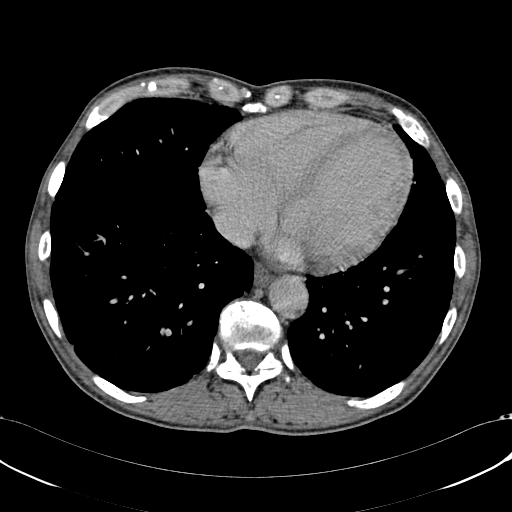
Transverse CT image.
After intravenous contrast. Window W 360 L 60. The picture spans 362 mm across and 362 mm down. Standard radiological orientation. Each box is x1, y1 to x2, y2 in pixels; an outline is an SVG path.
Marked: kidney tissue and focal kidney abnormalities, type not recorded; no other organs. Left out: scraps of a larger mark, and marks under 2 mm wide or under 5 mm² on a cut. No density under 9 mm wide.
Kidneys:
This slice is about 6 cm above the level of the kidneys and shows no kidney.